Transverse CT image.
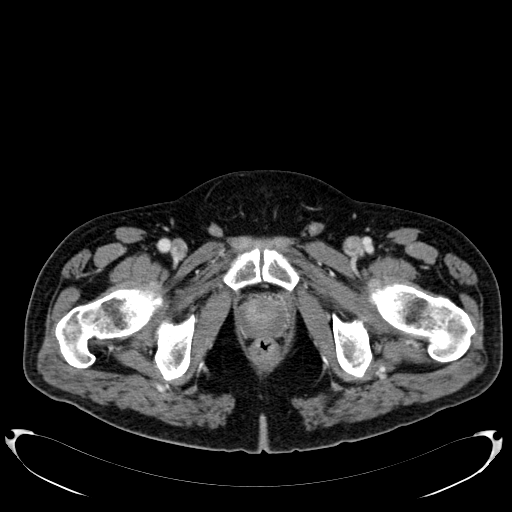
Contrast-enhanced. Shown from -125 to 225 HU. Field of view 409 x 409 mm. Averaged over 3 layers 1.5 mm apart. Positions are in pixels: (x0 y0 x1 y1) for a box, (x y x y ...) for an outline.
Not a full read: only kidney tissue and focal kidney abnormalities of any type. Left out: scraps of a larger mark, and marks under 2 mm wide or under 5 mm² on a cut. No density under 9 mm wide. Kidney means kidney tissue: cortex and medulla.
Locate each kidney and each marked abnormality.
This slice is about 21 cm below the level of the kidneys and shows no kidney.